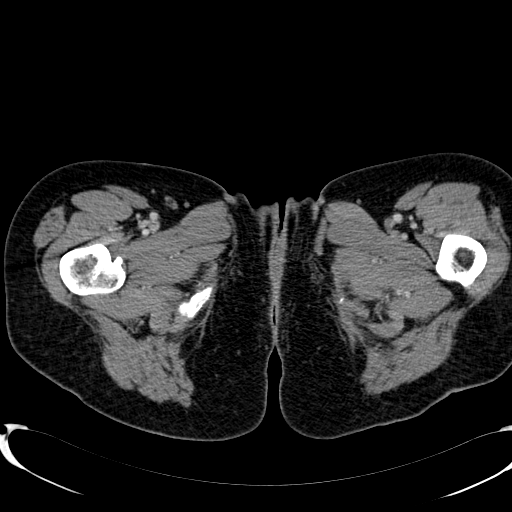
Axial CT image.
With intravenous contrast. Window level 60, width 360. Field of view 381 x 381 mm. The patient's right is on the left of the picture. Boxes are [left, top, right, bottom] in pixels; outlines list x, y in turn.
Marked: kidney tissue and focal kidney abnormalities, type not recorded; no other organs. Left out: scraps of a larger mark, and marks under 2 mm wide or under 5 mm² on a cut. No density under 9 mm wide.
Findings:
This slice is roughly 23 cm below the level of the kidneys and shows no kidney.